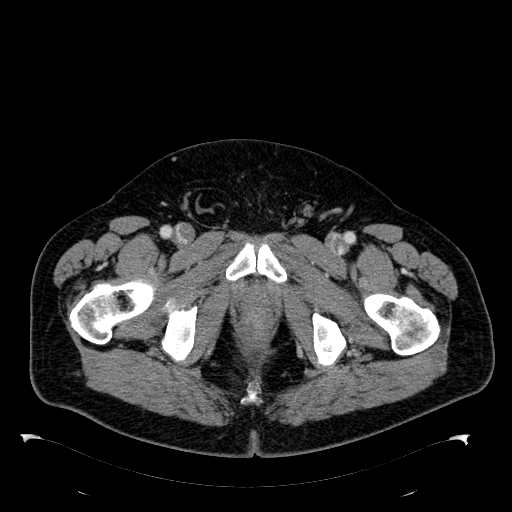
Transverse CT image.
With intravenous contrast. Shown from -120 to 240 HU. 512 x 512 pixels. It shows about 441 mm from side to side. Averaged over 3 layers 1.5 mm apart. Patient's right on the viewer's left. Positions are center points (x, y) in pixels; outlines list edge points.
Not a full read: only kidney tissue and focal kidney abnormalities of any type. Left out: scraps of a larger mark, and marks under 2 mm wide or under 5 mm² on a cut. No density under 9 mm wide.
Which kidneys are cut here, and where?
No kidney is on this slice, which lies about 21 cm below the level of the kidneys.
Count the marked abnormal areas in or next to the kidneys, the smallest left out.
None.